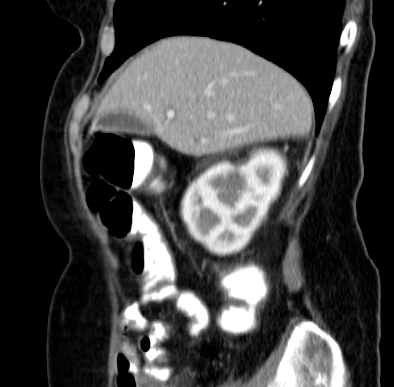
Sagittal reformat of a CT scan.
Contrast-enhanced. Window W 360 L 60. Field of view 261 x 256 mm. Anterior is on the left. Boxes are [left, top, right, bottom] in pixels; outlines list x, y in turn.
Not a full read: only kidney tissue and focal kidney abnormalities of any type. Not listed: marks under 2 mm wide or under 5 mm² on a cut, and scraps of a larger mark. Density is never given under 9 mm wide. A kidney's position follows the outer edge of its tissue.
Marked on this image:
Right kidney tissue: [181, 145, 288, 257].
No focal abnormality is marked in the right kidney on this image.